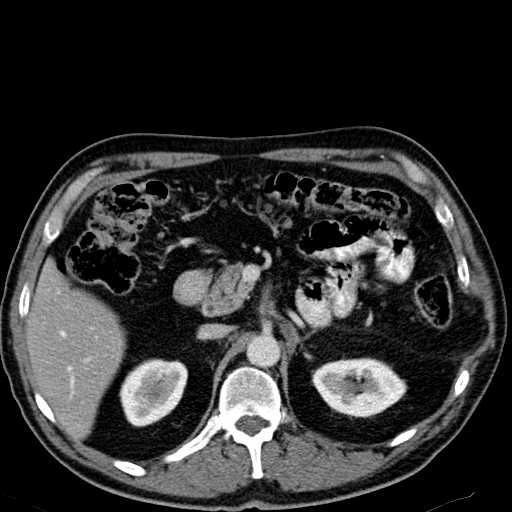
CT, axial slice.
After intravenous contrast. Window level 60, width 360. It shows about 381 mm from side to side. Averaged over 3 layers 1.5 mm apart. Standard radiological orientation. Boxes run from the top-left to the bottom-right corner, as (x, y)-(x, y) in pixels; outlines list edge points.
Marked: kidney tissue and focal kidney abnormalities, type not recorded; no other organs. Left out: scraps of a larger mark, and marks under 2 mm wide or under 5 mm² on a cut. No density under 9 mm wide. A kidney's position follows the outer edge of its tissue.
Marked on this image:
The right renal parenchyma is at (119, 358)-(189, 429); the slice crosses its upper third. Left kidney (311, 357)-(408, 419), at the level of its upper third.
Abnormality of the left kidney, at (365, 401)-(375, 406); only its edge is cut here.
The right kidney shows no marked abnormality here.